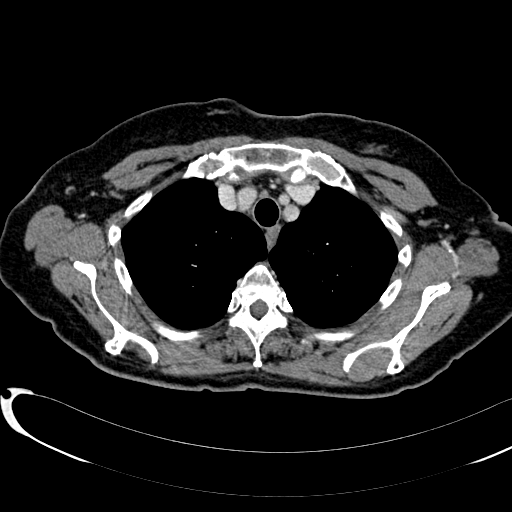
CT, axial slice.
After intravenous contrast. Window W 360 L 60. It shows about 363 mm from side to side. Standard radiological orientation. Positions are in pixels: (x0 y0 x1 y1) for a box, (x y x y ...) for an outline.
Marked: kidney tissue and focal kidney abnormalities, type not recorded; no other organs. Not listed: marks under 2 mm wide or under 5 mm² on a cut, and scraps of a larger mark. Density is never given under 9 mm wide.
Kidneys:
The slice lies above the level of the kidneys, by about 21 cm; no kidney tissue is cut.